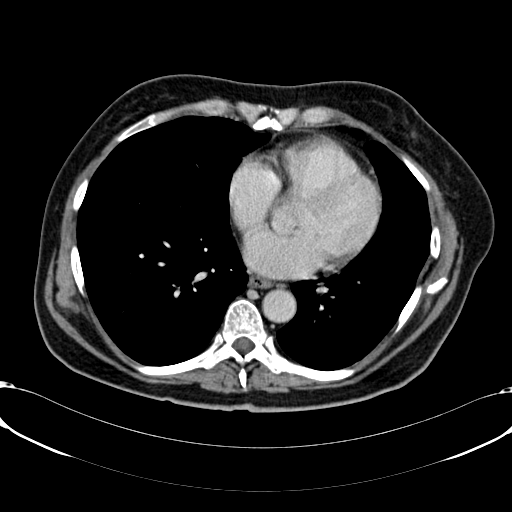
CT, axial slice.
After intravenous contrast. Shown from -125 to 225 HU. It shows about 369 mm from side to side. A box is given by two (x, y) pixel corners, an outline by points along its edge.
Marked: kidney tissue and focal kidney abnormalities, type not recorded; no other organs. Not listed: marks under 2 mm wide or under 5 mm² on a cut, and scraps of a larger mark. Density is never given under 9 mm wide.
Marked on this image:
This slice is about 9 cm above the level of the kidneys and shows no kidney.